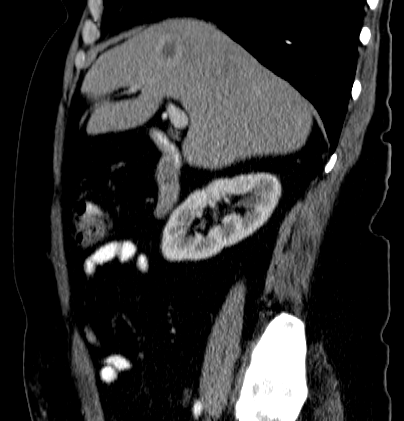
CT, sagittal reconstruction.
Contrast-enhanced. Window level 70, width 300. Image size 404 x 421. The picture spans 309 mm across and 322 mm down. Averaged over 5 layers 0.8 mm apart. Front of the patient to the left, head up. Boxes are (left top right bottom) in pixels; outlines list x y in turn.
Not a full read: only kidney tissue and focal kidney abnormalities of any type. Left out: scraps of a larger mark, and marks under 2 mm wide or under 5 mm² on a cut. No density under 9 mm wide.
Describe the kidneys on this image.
Right kidney tissue: outline (260 172 275 175 281 186 281 195 278 199 278 204 270 218 264 225 248 238 231 246 225 247 216 255 205 259 172 262 164 256 162 244 163 231 166 223 175 210 194 191 206 187 214 179 231 178 237 175).
No focal abnormality is recorded in the right kidney on this cut.